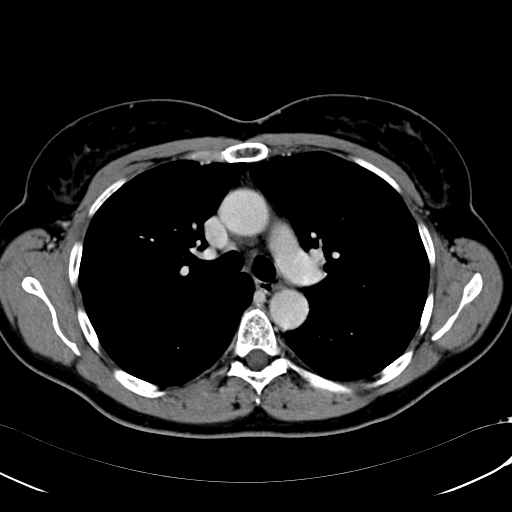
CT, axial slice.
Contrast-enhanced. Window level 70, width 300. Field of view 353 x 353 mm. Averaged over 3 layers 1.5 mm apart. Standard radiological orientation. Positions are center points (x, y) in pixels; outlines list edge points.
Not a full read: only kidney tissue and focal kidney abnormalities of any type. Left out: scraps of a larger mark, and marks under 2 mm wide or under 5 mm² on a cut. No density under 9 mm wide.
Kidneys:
The slice lies above the level of the kidneys, by about 17 cm; no kidney tissue is cut.